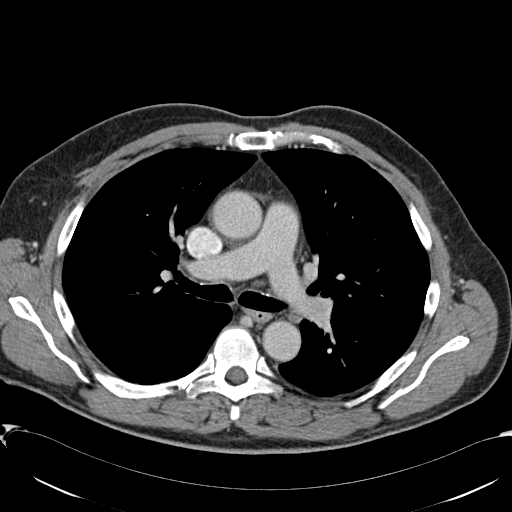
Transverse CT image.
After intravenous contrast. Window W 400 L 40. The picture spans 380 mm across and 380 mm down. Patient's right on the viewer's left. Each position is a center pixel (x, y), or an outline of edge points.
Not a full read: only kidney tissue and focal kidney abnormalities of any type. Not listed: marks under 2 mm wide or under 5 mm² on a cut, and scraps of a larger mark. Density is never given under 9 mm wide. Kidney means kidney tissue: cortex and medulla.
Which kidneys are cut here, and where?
No kidney is on this slice, which lies roughly 18 cm above the level of the kidney.
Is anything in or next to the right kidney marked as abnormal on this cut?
No.
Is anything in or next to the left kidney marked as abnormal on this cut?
No.